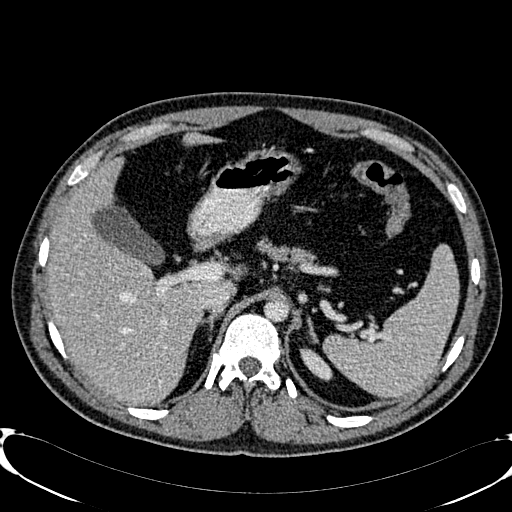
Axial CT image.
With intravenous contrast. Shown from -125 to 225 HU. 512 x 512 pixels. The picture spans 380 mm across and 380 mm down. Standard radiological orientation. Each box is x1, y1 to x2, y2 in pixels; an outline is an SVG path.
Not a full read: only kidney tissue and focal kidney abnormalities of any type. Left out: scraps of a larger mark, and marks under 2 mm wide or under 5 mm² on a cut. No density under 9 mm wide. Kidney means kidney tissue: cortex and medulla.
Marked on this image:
The right kidney ends at about this level. Left kidney tissue: outline M305 349H309L312 352L316 353L329 366L331 371L330 379L327 380L322 379L321 377L315 375L309 367L305 364V362L303 361L302 358V350Z, cut through its upper third.
No focal abnormality is marked in the left kidney on this image.